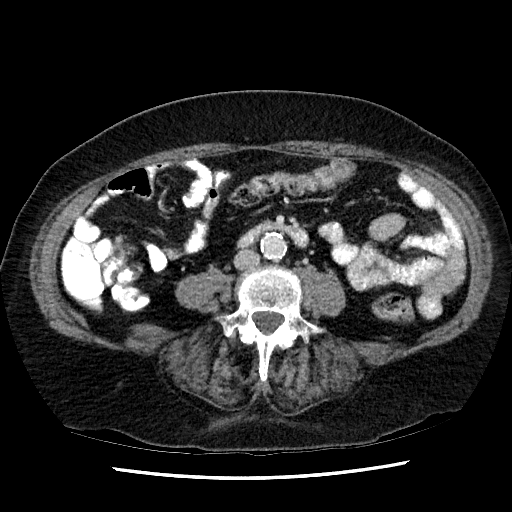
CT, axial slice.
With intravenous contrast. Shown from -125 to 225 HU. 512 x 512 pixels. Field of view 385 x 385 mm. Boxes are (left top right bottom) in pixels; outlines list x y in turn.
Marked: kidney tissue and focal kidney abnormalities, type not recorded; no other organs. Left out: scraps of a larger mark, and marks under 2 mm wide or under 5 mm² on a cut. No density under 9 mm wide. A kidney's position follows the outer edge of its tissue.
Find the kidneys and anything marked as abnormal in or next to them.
No kidney is on this slice, which lies less than 3 cm below the level of the kidneys.